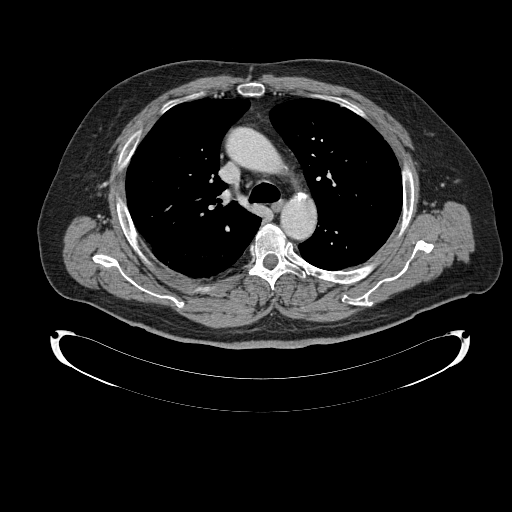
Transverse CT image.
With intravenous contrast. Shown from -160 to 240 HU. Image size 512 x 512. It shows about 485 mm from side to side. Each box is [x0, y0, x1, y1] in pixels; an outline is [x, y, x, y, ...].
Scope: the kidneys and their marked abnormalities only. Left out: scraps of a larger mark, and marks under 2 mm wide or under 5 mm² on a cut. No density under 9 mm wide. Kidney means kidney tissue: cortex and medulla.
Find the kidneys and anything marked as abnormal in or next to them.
This slice is roughly 18 cm above the level of the kidneys and shows no kidney.